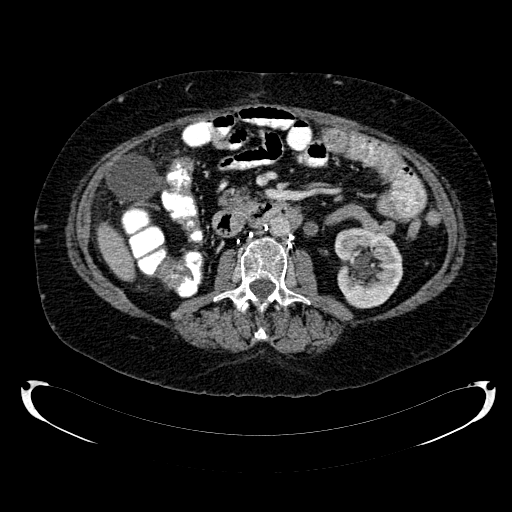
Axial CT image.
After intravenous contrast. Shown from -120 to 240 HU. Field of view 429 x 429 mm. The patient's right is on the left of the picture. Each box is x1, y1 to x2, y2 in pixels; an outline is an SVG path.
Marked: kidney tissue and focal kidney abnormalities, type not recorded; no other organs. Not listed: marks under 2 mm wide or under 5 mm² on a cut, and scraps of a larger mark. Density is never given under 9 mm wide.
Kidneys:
There is no right kidney. Left kidney tissue: outline M353 228L368 229L371 232L387 235L390 239L394 241L401 254L403 270L400 283L388 300L381 304L380 306L372 308L354 307L346 301L343 293L339 288L338 274L339 270L345 265L348 269V275L355 280H360L365 286L373 282L377 278V274L382 270L381 261L375 257L374 250L369 247L359 248L354 253V255L350 257L351 259H354L353 261H347L346 263L338 257L337 253L335 252V240L337 239L338 234L343 230Z.
- Marked area at the sinus of the left kidney, at x1=353 y1=253 x2=370 y2=277; lesion or part of the collecting system, not told apart; about 10 HU inside, close to water in density.